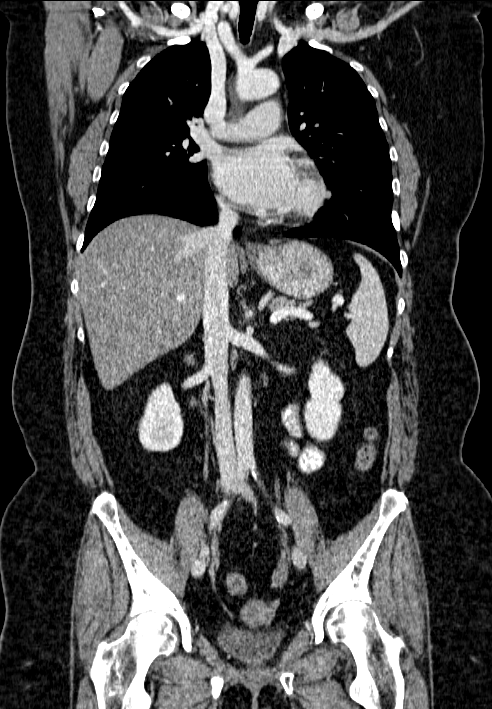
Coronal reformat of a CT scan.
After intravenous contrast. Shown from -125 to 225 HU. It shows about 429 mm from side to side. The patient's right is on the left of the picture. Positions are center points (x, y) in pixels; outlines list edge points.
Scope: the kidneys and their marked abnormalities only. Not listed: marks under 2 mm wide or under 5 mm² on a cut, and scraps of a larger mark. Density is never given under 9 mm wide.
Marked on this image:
Right kidney tissue: outline (161, 384) (167, 384) (171, 388) (173, 397) (180, 406) (180, 414) (182, 417) (183, 427) (179, 442) (175, 445) (173, 449) (169, 451) (151, 451) (149, 449) (146, 449) (142, 442) (141, 422) (145, 412) (146, 405) (149, 402) (151, 395). Left kidney tissue: outline (318, 361) (322, 361) (328, 365) (331, 371) (334, 374) (336, 374) (342, 381) (344, 387) (344, 393) (340, 401) (342, 415) (340, 417) (335, 434) (328, 441) (319, 441) (310, 436) (307, 432) (305, 422) (306, 404) (307, 401) (311, 398) (311, 392) (308, 388) (308, 380) (311, 376) (314, 364).
No focal abnormality is marked in the left kidney on this image.